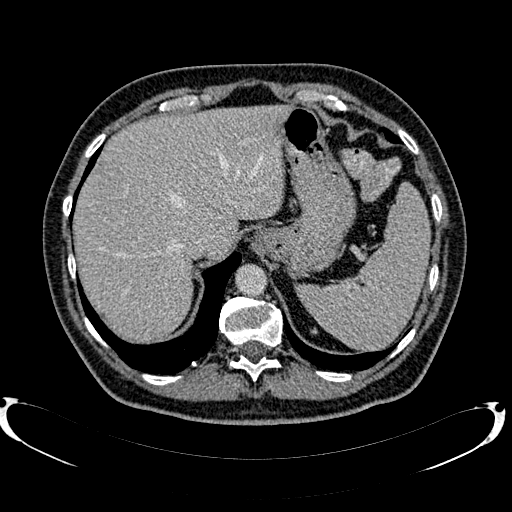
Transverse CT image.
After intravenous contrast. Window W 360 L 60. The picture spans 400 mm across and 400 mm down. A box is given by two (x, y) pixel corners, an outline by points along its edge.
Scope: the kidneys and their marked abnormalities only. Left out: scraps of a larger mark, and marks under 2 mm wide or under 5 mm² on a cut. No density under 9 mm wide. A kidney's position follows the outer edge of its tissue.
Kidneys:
This slice is less than 3 cm above the level of the kidneys and shows no kidney.